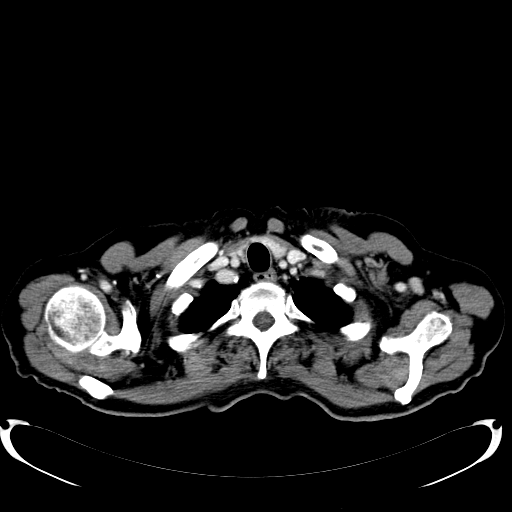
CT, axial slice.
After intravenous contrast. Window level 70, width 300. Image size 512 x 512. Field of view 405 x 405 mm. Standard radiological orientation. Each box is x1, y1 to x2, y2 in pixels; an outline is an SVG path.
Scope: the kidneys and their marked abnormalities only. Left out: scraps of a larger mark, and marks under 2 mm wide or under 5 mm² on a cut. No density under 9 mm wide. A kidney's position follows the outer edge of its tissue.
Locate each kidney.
No kidney is on this slice, which lies roughly 28 cm above the level of the kidney.
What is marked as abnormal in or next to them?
None.